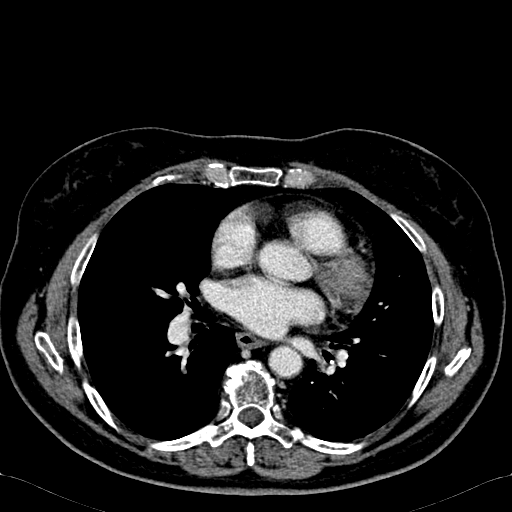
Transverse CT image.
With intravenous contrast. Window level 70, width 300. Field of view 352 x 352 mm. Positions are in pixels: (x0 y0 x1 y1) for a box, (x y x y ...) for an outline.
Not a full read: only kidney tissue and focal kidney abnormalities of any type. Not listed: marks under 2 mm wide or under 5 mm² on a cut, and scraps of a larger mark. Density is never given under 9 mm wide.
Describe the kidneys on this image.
No kidney is on this slice, which lies roughly 12 cm above the level of the kidney.